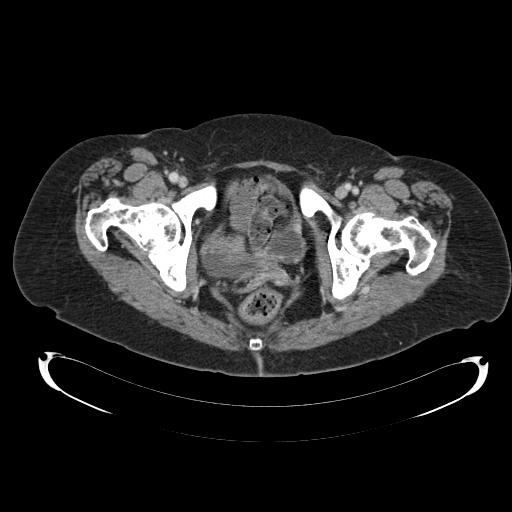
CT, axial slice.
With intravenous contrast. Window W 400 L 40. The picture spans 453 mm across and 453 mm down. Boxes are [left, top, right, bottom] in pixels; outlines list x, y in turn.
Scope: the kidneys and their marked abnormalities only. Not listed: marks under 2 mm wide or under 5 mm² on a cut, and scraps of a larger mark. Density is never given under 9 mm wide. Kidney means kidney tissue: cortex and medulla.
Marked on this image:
The slice lies below the level of the kidneys, by roughly 16 cm; no kidney tissue is cut.